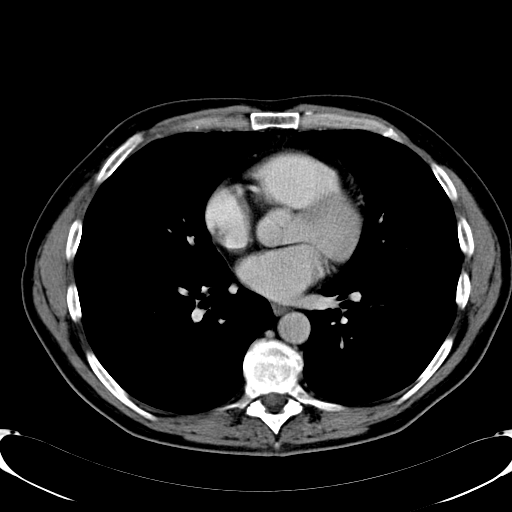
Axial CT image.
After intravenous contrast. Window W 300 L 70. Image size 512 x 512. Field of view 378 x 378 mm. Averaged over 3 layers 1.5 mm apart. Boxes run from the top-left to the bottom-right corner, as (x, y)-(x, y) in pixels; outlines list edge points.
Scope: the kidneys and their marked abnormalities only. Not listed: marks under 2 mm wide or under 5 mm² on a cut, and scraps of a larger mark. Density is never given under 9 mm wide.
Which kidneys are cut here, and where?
No kidney is on this slice, which lies about 12 cm above the level of the kidney.
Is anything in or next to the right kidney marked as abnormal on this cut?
No.
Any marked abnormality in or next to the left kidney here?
No.